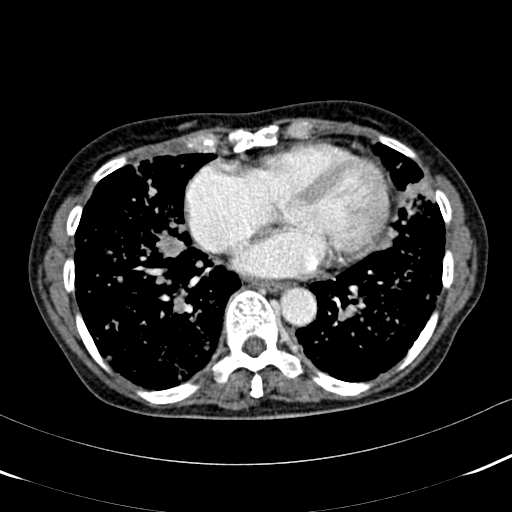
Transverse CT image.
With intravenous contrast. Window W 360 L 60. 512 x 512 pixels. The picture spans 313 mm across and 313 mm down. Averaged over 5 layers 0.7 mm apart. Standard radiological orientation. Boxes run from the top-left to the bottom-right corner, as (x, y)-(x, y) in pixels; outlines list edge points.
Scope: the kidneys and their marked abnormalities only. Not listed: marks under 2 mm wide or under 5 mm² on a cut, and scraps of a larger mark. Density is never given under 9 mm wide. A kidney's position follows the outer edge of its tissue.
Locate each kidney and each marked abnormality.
This slice is about 6 cm above the level of the kidneys and shows no kidney.